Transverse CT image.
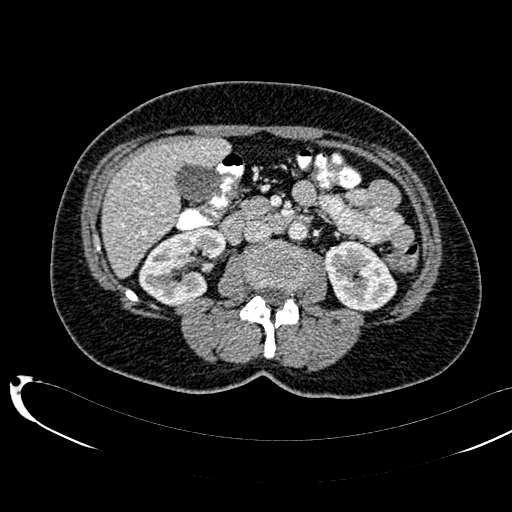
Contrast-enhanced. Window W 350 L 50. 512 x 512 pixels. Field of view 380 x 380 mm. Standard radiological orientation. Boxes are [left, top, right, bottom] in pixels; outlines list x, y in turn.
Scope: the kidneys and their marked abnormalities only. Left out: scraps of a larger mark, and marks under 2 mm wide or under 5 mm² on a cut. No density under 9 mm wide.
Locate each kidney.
Right kidney tissue: [137, 227, 228, 306]. The left renal parenchyma is at [323, 240, 398, 312], at the level of its lower pole.
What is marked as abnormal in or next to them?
No focal lesion is recorded in either kidney on this cut.